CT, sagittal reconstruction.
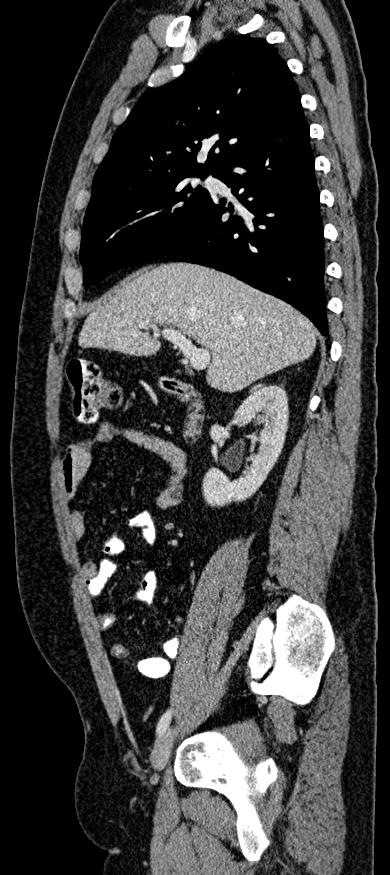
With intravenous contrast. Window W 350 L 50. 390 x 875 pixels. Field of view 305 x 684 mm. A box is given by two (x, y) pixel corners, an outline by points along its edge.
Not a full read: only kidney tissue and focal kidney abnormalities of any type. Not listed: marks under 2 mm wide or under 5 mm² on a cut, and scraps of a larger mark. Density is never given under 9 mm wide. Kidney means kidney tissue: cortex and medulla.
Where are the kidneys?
Right kidney (201, 384)-(290, 510).
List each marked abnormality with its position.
No focal lesion is recorded in the right kidney on this cut.